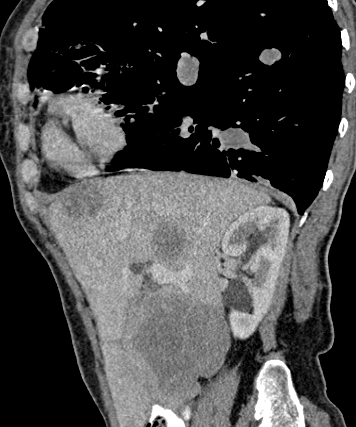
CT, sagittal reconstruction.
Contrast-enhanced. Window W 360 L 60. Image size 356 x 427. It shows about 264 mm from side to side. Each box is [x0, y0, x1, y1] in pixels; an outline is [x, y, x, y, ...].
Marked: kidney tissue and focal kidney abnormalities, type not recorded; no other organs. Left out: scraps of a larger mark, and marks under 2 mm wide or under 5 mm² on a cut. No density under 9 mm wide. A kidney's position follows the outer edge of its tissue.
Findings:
Right kidney tissue: [220, 204, 292, 341].
The right kidney shows no marked focal lesion here.